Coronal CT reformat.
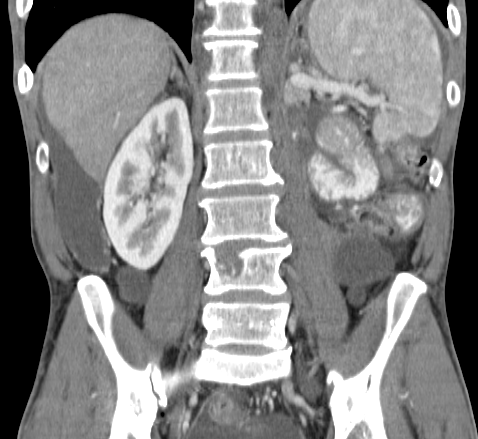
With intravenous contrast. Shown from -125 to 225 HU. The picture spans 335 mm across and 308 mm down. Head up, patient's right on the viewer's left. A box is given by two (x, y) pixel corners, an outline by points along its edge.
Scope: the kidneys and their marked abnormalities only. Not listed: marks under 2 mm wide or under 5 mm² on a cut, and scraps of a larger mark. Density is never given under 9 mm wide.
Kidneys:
Right kidney (101, 94)-(195, 273). The left renal fossa holds no kidney.
No focal lesion is recorded in the right kidney on this cut.